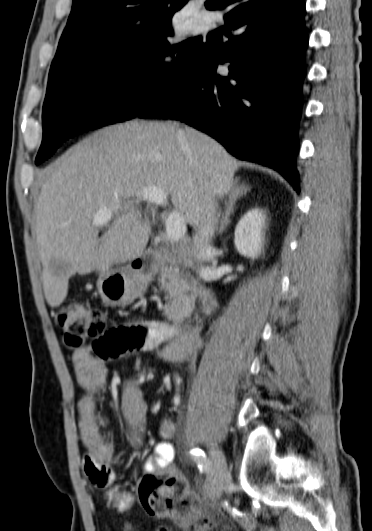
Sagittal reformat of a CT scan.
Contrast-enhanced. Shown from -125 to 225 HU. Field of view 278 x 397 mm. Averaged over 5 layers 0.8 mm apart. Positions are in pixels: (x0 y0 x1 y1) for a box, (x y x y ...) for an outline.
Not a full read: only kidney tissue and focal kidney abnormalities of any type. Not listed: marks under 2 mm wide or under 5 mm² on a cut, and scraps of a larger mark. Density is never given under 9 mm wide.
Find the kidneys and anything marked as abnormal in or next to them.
Right kidney (233 207 270 261).
No focal abnormality is marked in the right kidney on this image.